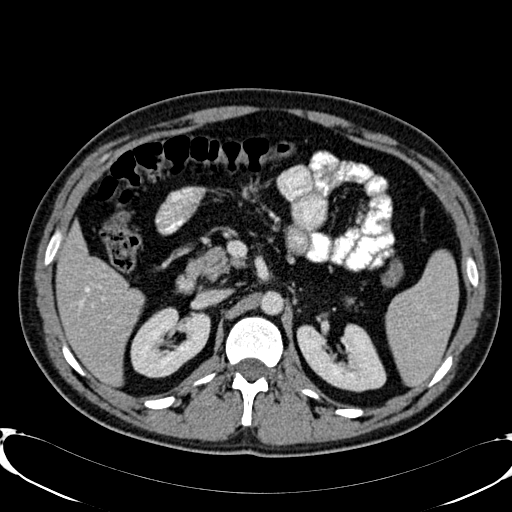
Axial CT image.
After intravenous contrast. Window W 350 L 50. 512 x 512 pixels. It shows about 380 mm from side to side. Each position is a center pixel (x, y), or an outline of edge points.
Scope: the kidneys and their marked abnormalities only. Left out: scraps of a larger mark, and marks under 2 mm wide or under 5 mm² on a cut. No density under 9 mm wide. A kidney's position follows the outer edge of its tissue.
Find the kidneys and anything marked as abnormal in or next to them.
Right kidney tissue: outline (168, 308) (177, 310) (178, 321) (176, 326) (169, 334) (165, 335) (159, 342) (158, 348) (160, 350) (167, 350) (169, 352) (171, 352) (183, 343) (191, 335) (190, 319) (194, 316) (204, 315) (208, 319) (210, 318) (210, 333) (207, 342) (201, 350) (170, 375) (164, 378) (149, 378) (136, 369) (131, 357) (132, 344) (136, 334) (142, 325) (156, 313), cut through its interpolar region. Left kidney tissue: outline (349, 324) (355, 324) (364, 330) (371, 341) (378, 358) (382, 364) (385, 381) (378, 388) (354, 391) (340, 388) (329, 383) (323, 379) (309, 364) (301, 349) (299, 339) (297, 339) (297, 333) (303, 327) (302, 326) (317, 330) (323, 336) (324, 346) (327, 349) (330, 356) (335, 361) (341, 364) (347, 365) (354, 360) (348, 356) (347, 349) (341, 341) (345, 329), at the level of its interpolar region.
No focal abnormality is marked in either kidney on this image.